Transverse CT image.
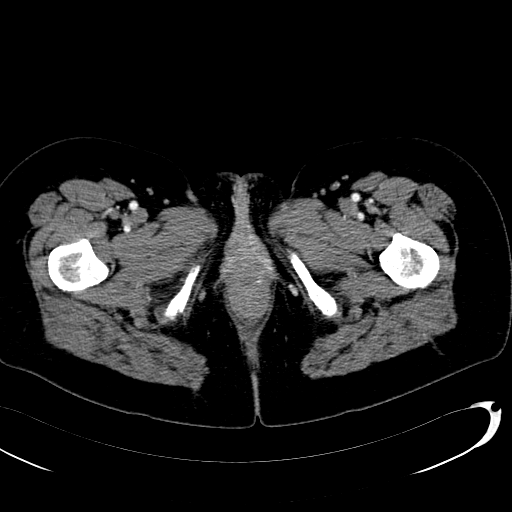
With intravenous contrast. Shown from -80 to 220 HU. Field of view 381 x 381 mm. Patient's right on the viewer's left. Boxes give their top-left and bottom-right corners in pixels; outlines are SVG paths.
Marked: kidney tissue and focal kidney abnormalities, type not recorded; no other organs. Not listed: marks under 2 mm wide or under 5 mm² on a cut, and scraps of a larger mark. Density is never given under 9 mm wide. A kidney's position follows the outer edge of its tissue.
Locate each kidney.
No kidney is on this slice, which lies roughly 21 cm below the level of the kidneys.
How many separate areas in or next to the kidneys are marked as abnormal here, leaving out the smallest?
None.